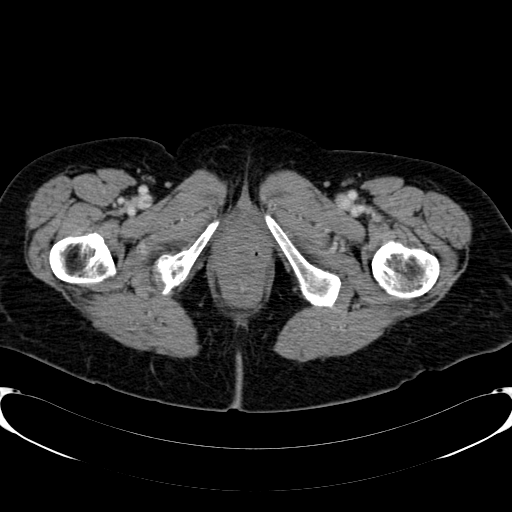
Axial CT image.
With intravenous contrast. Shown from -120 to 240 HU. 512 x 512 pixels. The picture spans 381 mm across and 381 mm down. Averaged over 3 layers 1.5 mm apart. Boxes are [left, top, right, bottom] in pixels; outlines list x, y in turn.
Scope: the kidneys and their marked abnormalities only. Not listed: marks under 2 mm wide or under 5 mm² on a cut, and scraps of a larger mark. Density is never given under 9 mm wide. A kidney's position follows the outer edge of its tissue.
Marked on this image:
This slice is about 19 cm below the level of the kidneys and shows no kidney.